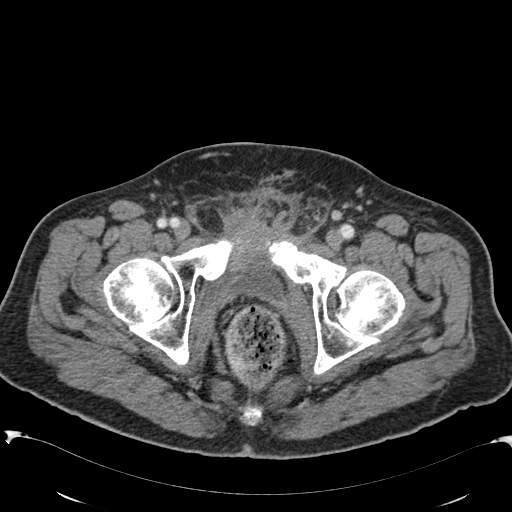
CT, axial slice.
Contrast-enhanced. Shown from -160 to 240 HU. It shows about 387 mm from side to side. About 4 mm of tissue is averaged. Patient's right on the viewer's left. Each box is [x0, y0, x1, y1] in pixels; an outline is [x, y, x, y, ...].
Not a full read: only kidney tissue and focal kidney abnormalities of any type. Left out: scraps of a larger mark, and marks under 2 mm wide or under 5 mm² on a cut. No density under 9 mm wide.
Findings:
No kidney is on this slice, which lies about 18 cm below the level of the kidneys.